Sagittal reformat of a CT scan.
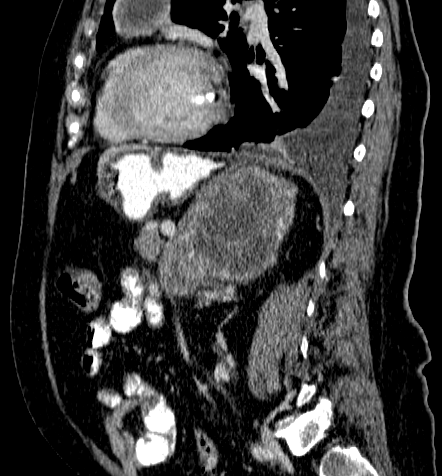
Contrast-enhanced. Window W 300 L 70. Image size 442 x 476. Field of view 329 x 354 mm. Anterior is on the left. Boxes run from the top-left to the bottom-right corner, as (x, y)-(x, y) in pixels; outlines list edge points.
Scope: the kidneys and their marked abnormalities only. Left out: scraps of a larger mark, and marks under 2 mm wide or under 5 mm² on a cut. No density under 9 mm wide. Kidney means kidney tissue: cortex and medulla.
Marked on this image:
No left kidney tissue is outlined on this cut, only the mass.
122 x 75 mm mass next to the left kidney, outline (236, 165) (250, 165) (252, 167) (262, 167) (293, 186) (292, 210) (280, 235) (274, 255) (268, 264) (260, 272) (260, 274) (255, 274) (247, 280) (227, 280) (225, 278) (214, 278) (211, 276) (209, 278) (201, 280) (199, 281) (200, 283) (191, 292) (188, 292) (182, 296) (170, 296) (166, 292) (158, 272) (164, 252) (177, 235) (180, 228) (183, 226) (182, 222) (196, 198) (208, 185) (230, 173) (232, 170) (231, 168); more likely arising from the adrenal gland than from the kidney; mean about 45 HU.